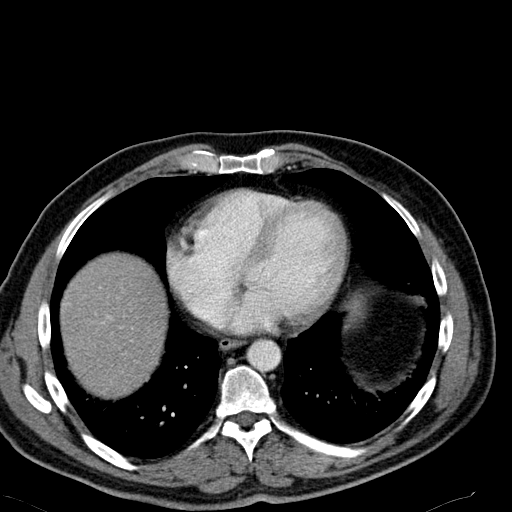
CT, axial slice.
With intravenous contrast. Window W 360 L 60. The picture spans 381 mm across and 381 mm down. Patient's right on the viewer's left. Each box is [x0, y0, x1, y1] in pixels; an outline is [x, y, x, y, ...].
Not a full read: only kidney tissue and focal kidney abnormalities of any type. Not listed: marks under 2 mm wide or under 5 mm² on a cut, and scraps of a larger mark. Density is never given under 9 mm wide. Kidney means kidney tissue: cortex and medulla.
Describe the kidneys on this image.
No kidney is on this slice, which lies roughly 9 cm above the level of the kidneys.